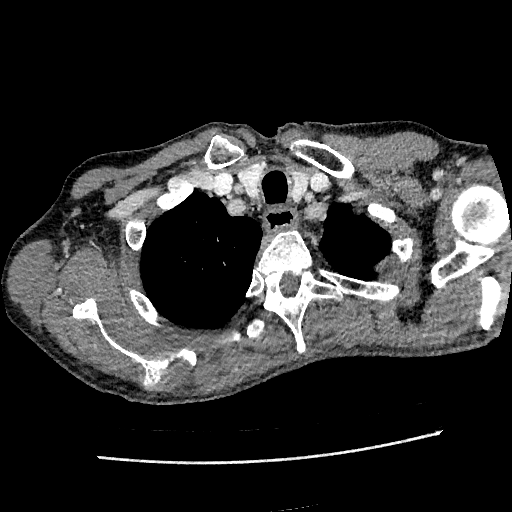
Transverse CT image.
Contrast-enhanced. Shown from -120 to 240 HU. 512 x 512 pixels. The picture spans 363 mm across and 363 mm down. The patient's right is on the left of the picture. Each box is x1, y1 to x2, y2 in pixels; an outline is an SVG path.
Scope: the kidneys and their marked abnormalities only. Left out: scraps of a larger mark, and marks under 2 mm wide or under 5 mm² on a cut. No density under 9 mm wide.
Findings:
This slice is about 20 cm above the level of the kidneys and shows no kidney.